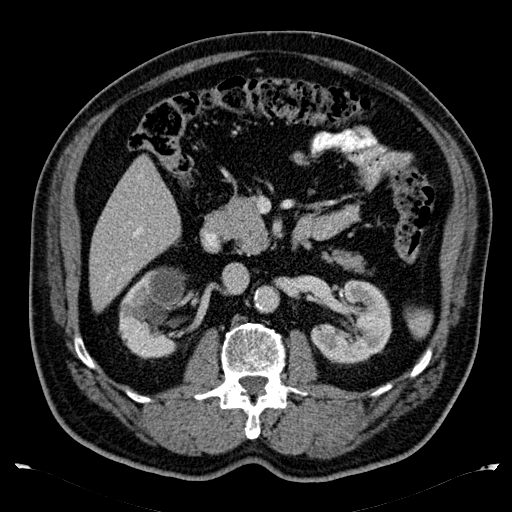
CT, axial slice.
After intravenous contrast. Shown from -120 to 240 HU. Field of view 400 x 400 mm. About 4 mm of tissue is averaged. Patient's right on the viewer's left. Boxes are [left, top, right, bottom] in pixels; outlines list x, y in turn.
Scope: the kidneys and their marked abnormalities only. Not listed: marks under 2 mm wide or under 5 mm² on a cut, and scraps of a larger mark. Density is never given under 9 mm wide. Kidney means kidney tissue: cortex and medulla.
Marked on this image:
Right kidney tissue: outline [149, 272, 149, 274, 153, 272, 150, 280, 152, 293, 164, 305, 152, 300, 149, 300, 146, 306, 145, 317, 148, 318, 148, 321, 143, 319, 141, 321, 141, 323, 147, 326, 152, 334, 165, 335, 166, 337, 173, 340, 177, 345, 176, 350, 172, 354, 158, 359, 152, 357, 148, 359, 135, 354, 127, 345, 128, 339, 123, 338, 123, 334, 123, 333, 121, 335, 120, 331, 120, 312, 124, 298, 133, 286], cut through its middle third. Left kidney tissue: outline [349, 280, 358, 280, 359, 282, 366, 282, 375, 285, 384, 294, 385, 299, 388, 301, 390, 308, 390, 319, 392, 320, 392, 334, 390, 335, 388, 343, 385, 345, 383, 351, 376, 353, 375, 355, 371, 356, 365, 361, 357, 362, 356, 364, 340, 364, 339, 362, 332, 361, 326, 357, 312, 342, 311, 334, 312, 330, 316, 326, 329, 324, 334, 326, 336, 332, 337, 329, 340, 332, 346, 335, 346, 338, 348, 340, 355, 340, 357, 337, 360, 336, 362, 333, 357, 328, 357, 316, 361, 314, 362, 311, 365, 309, 365, 306, 361, 302, 348, 302, 344, 298, 344, 284], at the level of its middle third.
Focal abnormality of the right kidney, posterolateral part, 5 by 5 mm, at [121, 337, 129, 345].
Focal abnormality of the right kidney, 21 by 17 mm, at [145, 299, 169, 326]; average density 5 HU, close to water in density.
Focal abnormality of the right kidney, anteromedial part, 30 by 28 mm, at [149, 266, 186, 306]; average density 10 HU, near water density.
Left renal focal abnormality, at [316, 327, 323, 332]; smaller than 5 mm in this plane.